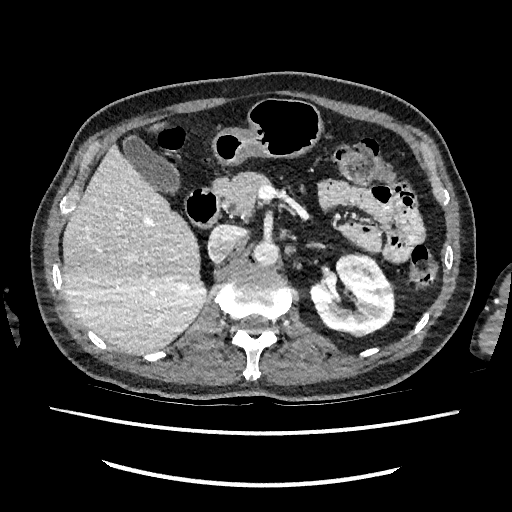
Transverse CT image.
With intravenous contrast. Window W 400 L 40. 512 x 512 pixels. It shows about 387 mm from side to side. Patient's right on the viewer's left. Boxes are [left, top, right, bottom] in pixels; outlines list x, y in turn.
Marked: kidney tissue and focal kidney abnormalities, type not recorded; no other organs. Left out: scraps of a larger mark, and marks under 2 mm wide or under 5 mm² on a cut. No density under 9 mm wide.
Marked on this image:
The right renal fossa holds no kidney. Left kidney tissue: outline [346, 255, 362, 255, 373, 259, 389, 283, 388, 287, 382, 290, 383, 293, 385, 295, 394, 294, 394, 307, 392, 318, 388, 323, 383, 325, 381, 328, 362, 336, 355, 336, 355, 334, 330, 328, 326, 325, 320, 318, 311, 297, 312, 286, 315, 283, 322, 283, 329, 292, 336, 298, 341, 306, 351, 309, 354, 309, 356, 307, 359, 303, 359, 301, 349, 288, 348, 284, 341, 280, 336, 270, 337, 261, 342, 256].
- Lesion of the left kidney, lateral part, 11 by 7 mm, at [381, 282, 396, 296].